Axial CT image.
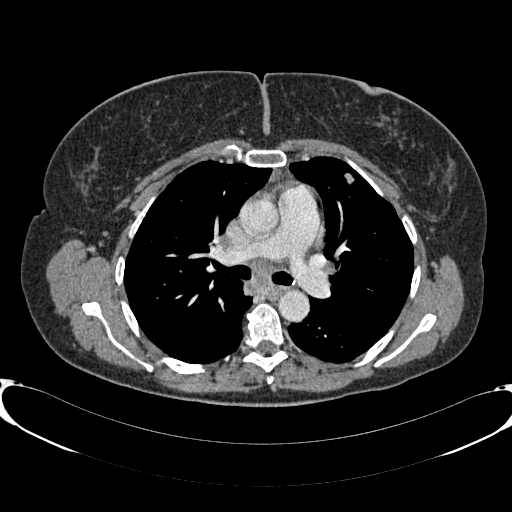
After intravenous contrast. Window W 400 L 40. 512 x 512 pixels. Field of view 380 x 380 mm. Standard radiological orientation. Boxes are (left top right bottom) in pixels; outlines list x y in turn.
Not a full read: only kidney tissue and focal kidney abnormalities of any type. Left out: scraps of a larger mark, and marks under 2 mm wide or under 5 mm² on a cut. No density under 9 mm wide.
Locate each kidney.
No kidney is on this slice, which lies roughly 12 cm above the level of the kidneys.
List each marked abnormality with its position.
None.